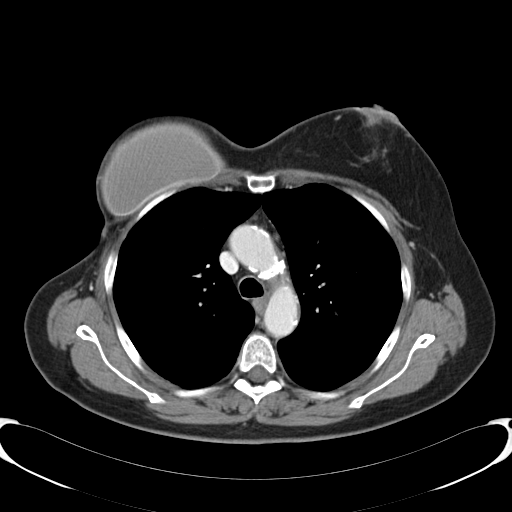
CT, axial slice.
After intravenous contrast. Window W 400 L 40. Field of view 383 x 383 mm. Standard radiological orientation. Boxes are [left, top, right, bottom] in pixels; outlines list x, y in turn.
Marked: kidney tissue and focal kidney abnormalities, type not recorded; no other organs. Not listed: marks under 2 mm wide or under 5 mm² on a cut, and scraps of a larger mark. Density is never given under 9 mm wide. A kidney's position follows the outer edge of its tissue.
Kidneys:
The slice lies above the level of the kidneys, by roughly 18 cm; no kidney tissue is cut.